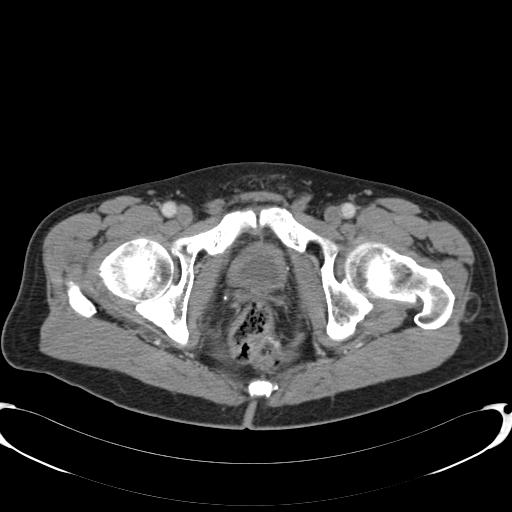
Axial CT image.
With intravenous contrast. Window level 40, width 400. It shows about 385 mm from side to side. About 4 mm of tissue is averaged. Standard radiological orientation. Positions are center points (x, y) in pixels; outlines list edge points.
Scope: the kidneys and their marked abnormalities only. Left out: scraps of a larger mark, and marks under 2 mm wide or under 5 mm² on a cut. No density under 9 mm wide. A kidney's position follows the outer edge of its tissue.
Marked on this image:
The slice lies below the level of the kidneys, by roughly 17 cm; no kidney tissue is cut.